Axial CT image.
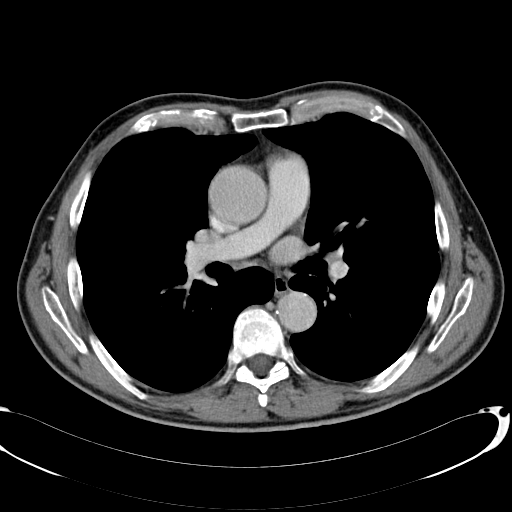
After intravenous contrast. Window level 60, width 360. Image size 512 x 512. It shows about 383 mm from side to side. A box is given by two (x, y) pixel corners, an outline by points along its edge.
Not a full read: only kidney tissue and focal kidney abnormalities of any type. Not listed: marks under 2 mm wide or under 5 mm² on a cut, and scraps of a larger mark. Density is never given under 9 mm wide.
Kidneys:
No kidney is on this slice, which lies roughly 16 cm above the level of the kidneys.